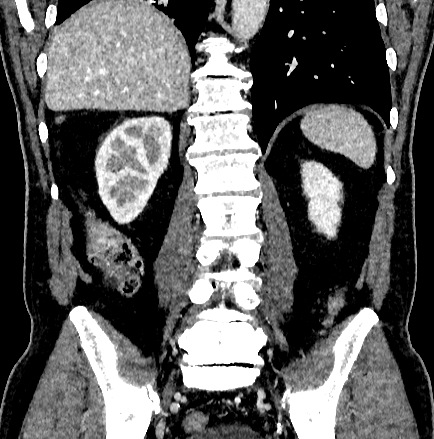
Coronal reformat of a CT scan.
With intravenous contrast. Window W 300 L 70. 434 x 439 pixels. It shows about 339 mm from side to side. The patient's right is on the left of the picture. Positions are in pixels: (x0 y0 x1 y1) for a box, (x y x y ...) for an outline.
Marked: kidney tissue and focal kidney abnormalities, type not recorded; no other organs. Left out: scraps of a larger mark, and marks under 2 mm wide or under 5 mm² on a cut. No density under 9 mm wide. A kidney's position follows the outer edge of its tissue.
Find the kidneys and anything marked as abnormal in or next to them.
Right kidney tissue: outline (150 116 159 116 165 118 169 120 172 125 171 134 173 137 171 142 170 158 167 163 168 166 166 170 162 172 162 175 158 179 157 185 146 205 130 221 126 223 119 222 116 221 104 202 104 198 102 196 100 197 98 192 99 187 94 163 96 155 105 137 124 120). Left kidney tissue: outline (310 160 317 160 330 168 331 173 341 180 345 187 344 206 341 208 343 219 341 221 339 232 336 236 330 238 327 236 320 236 315 232 310 225 309 213 307 211 307 203 305 201 306 196 302 194 300 191 299 170 302 164).
No focal abnormality is marked in either kidney on this image.